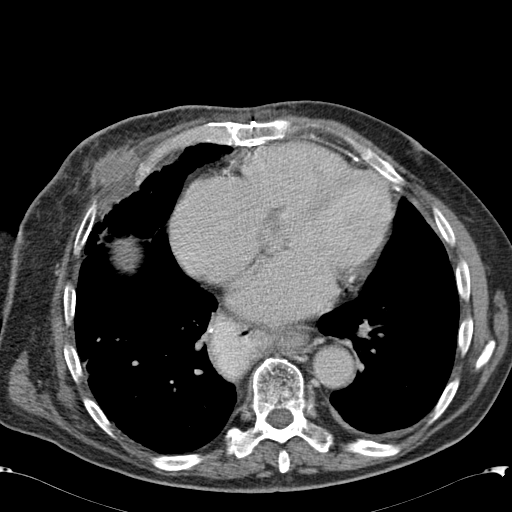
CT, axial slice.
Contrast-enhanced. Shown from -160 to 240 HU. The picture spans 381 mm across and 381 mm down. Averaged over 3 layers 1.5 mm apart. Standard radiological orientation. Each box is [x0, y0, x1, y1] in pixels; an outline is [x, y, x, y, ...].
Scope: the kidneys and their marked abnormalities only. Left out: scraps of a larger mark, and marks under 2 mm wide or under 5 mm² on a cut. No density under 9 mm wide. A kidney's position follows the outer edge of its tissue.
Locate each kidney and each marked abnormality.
No kidney is on this slice, which lies roughly 9 cm above the level of the kidneys.